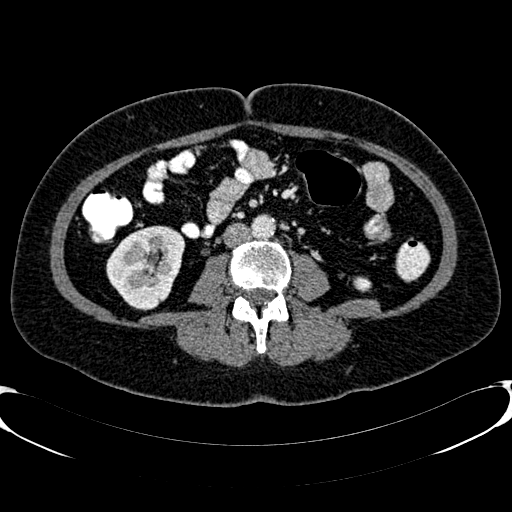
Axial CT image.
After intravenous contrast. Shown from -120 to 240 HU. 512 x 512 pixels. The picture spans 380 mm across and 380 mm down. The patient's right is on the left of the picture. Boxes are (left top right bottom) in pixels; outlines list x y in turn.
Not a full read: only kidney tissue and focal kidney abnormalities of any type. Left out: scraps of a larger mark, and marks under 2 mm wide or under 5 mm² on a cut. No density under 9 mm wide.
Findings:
Right kidney tissue: (104 223 188 313), at the level of its lower pole. The left renal fossa holds no kidney.
The right kidney shows no marked focal lesion here.